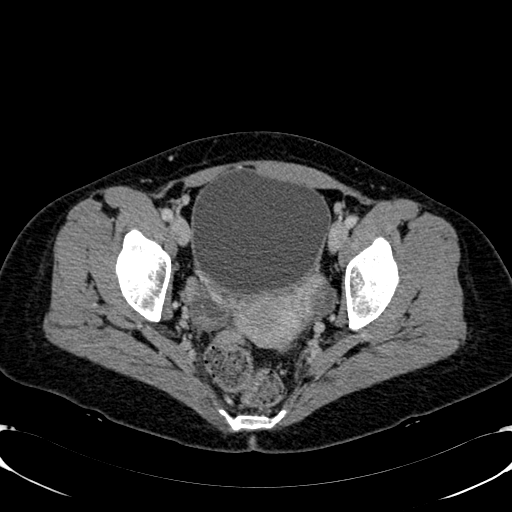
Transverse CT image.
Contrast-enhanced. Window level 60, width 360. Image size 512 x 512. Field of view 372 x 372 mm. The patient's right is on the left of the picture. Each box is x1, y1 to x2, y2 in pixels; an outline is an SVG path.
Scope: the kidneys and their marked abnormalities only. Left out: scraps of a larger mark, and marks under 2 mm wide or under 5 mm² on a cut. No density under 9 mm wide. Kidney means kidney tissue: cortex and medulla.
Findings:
No kidney is on this slice, which lies about 12 cm below the level of the kidneys.